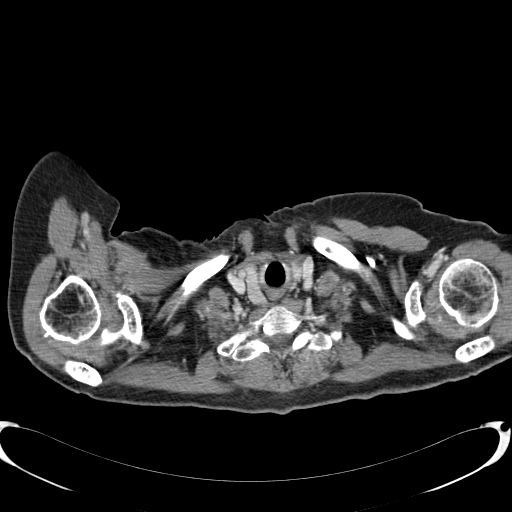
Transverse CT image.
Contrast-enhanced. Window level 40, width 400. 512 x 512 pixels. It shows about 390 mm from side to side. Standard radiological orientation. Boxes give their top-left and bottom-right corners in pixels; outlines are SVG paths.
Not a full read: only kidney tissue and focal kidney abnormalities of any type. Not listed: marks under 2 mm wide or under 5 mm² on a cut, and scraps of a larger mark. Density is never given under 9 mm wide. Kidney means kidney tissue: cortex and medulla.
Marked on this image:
This slice is about 27 cm above the level of the kidney and shows no kidney.